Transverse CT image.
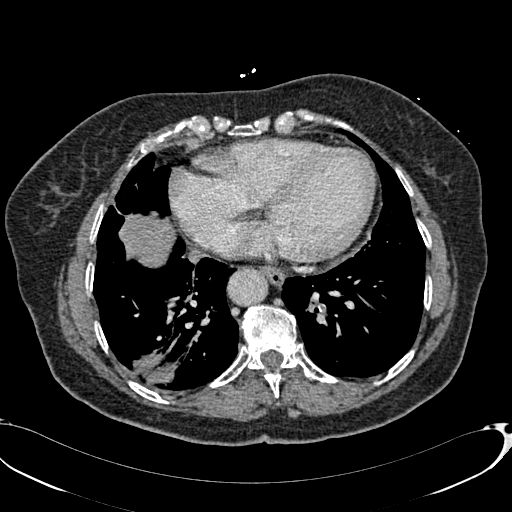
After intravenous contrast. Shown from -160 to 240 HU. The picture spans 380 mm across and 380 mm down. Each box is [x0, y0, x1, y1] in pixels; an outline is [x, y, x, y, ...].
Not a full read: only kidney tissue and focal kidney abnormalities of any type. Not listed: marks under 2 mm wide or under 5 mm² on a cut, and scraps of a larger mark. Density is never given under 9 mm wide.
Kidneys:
No kidney is on this slice, which lies about 9 cm above the level of the kidneys.